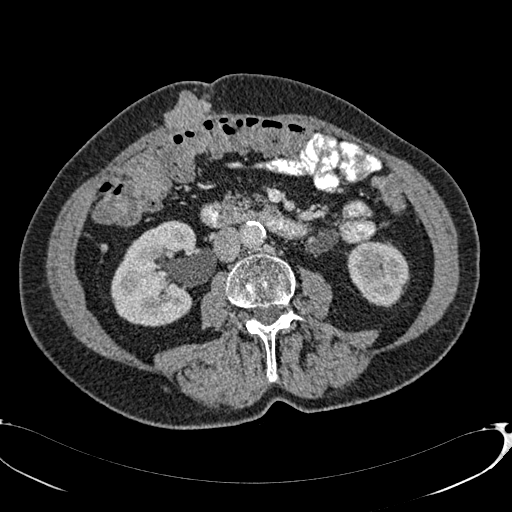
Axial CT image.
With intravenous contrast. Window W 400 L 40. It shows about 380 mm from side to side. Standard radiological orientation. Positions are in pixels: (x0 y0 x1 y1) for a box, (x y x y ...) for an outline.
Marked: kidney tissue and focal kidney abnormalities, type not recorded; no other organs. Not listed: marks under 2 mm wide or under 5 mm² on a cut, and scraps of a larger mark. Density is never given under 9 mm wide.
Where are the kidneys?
Right kidney tissue: (110 219 198 328). Left kidney tissue: (347 241 410 308), at the level of its lower third.
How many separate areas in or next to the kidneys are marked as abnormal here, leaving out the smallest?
None.
No focal abnormality is marked in either kidney on this image.